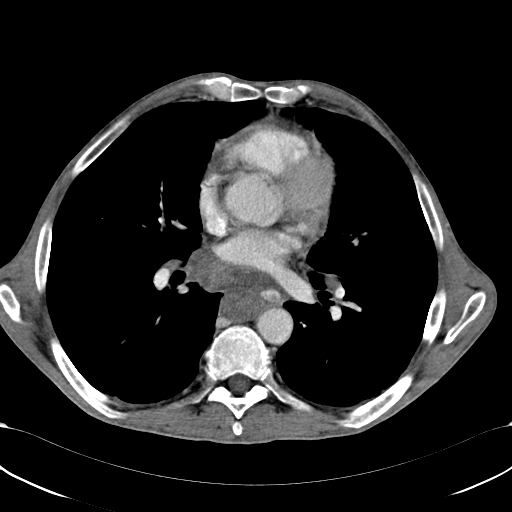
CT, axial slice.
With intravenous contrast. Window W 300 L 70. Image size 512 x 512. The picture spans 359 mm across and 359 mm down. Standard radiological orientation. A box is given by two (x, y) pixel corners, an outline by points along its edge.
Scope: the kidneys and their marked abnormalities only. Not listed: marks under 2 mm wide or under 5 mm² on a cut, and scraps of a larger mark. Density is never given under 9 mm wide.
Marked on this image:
No kidney is on this slice, which lies about 16 cm above the level of the kidney.